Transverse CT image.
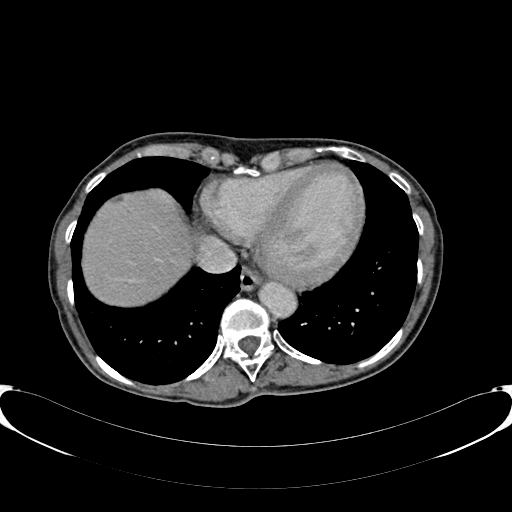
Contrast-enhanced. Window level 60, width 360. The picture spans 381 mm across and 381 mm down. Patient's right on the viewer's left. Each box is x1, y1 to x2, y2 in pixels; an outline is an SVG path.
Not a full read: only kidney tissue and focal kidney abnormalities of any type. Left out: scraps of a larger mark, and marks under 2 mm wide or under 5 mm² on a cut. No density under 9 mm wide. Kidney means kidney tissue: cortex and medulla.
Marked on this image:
No kidney is on this slice, which lies roughly 5 cm above the level of the kidneys.